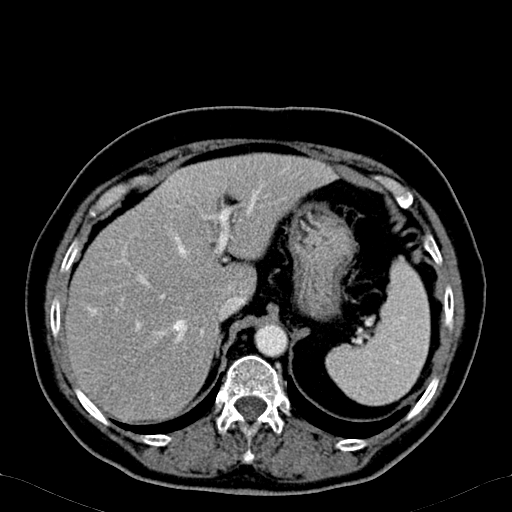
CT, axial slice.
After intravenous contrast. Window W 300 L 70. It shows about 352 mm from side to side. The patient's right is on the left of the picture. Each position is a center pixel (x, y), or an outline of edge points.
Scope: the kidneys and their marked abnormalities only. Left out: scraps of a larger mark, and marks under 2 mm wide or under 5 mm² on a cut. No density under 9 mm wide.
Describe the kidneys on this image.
This slice is about 3 cm above the level of the kidney and shows no kidney.